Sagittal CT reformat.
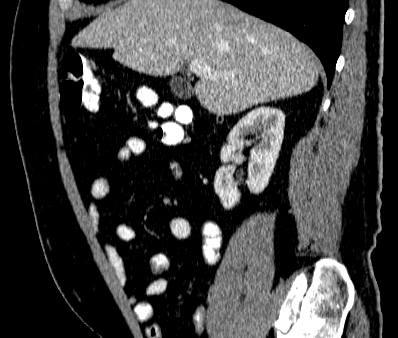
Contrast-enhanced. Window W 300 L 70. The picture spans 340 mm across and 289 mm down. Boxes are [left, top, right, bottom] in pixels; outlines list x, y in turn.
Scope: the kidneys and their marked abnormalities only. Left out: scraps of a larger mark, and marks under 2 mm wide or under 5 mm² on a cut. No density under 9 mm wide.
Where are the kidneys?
Right kidney tissue: in two parts, outline [220, 167, 228, 167, 233, 169, 231, 171, 233, 185, 240, 192, 239, 200, 237, 202, 235, 202, 232, 207, 227, 207, 215, 193, 214, 177] and outline [259, 107, 272, 107, 274, 109, 279, 109, 284, 116, 285, 128, 283, 131, 283, 138, 281, 141, 276, 165, 265, 185, 265, 188, 262, 193, 252, 193, 248, 189, 248, 163, 260, 141, 262, 135, 260, 133, 253, 133, 250, 135, 246, 141, 246, 144, 239, 147, 236, 151, 234, 151, 228, 160, 224, 160, 221, 157, 221, 151, 227, 144, 229, 133, 234, 126, 246, 114, 249, 114, 254, 109, 257, 109].
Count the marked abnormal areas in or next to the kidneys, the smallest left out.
None.
No focal abnormality is recorded in the right kidney on this cut.